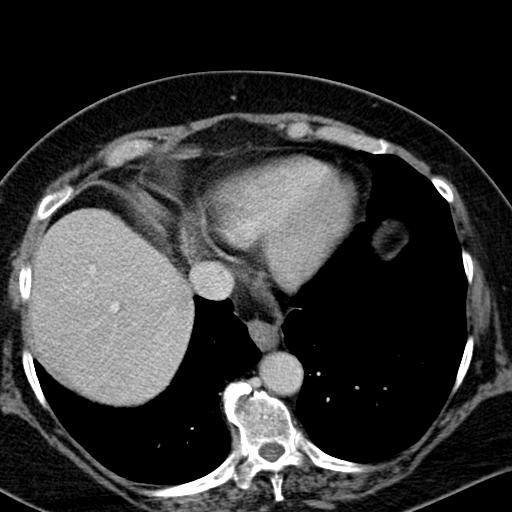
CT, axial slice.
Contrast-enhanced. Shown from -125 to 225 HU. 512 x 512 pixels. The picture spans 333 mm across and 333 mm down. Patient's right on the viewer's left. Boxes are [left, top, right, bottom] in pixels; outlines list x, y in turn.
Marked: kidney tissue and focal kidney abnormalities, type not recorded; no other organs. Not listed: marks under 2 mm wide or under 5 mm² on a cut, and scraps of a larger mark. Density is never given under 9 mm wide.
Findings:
No kidney is on this slice, which lies about 6 cm above the level of the kidneys.